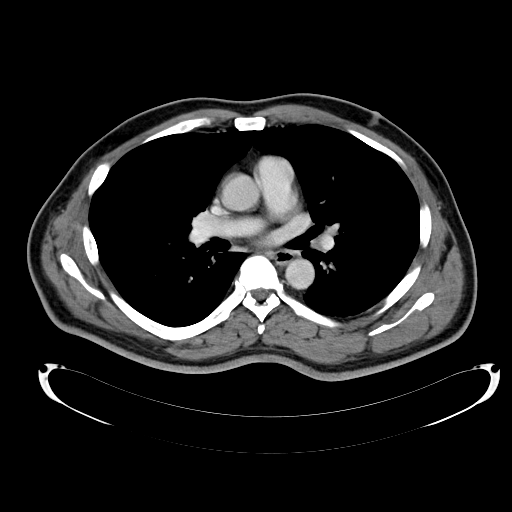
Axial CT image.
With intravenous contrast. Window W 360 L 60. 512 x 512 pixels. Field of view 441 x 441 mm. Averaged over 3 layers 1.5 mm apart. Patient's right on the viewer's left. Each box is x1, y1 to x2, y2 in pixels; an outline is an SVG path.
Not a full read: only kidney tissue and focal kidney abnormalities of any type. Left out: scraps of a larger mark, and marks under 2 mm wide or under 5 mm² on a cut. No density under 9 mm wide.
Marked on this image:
The slice lies above the level of the kidneys, by roughly 13 cm; no kidney tissue is cut.